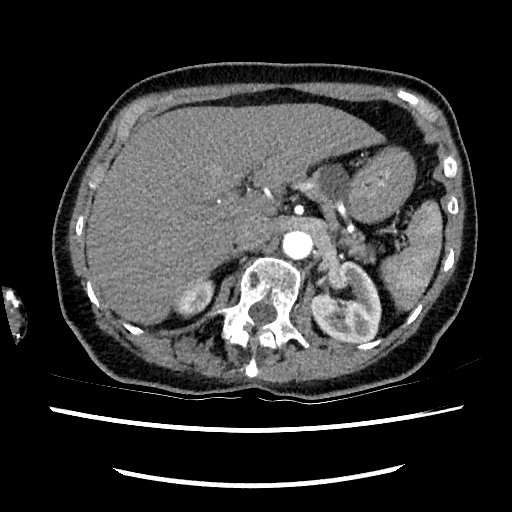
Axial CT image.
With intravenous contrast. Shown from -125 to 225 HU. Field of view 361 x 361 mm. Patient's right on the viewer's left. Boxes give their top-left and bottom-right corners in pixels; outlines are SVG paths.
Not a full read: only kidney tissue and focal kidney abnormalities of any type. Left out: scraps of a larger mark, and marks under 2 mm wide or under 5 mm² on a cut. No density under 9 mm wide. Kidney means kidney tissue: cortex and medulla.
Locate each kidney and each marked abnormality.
The right renal parenchyma is at x1=176 y1=280 x2=215 y2=316, at the level of its upper pole. The left renal parenchyma is at x1=310 y1=260 x2=383 y2=345, cut through its interpolar region.
No focal abnormality is marked in either kidney on this image.